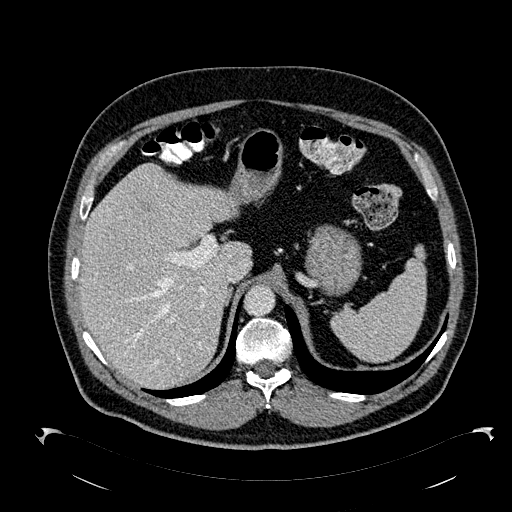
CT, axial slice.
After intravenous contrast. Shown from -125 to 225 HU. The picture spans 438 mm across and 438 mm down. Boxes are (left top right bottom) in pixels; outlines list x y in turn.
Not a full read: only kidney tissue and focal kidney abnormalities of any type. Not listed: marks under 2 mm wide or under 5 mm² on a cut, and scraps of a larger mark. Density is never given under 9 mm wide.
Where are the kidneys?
This slice is less than 3 cm above the level of the kidneys and shows no kidney.
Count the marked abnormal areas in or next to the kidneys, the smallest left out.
None.